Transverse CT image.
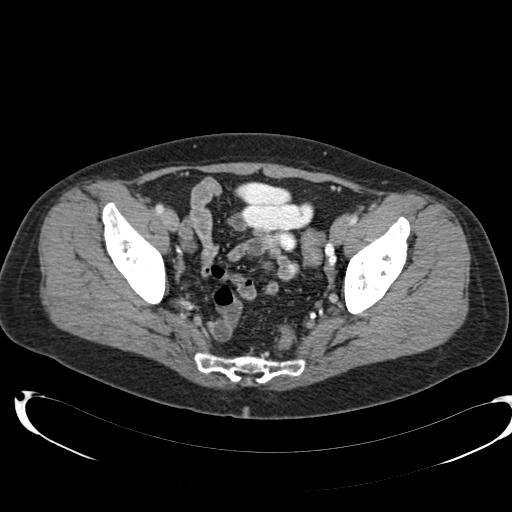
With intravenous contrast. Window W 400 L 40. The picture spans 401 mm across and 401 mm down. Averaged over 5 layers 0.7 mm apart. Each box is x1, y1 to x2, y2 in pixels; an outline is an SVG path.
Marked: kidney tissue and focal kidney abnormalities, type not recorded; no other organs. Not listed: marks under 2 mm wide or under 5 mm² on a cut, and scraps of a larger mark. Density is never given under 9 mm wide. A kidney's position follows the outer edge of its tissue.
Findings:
The slice lies below the level of the kidneys, by roughly 9 cm; no kidney tissue is cut.